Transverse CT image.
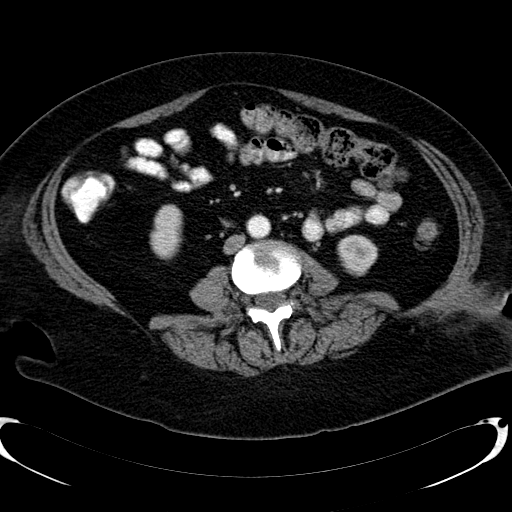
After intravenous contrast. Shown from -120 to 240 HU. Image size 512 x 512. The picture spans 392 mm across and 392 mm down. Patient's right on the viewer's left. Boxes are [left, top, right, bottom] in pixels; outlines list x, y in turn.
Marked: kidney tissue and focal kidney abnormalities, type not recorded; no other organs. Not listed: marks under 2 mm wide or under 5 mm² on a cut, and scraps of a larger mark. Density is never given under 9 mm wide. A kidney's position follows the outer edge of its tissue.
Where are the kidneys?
Right kidney [148, 203, 185, 261]. The left renal parenchyma is at [336, 234, 379, 276]; the slice crosses its lower pole.
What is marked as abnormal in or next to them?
No lesion is recorded in either kidney on this cut.